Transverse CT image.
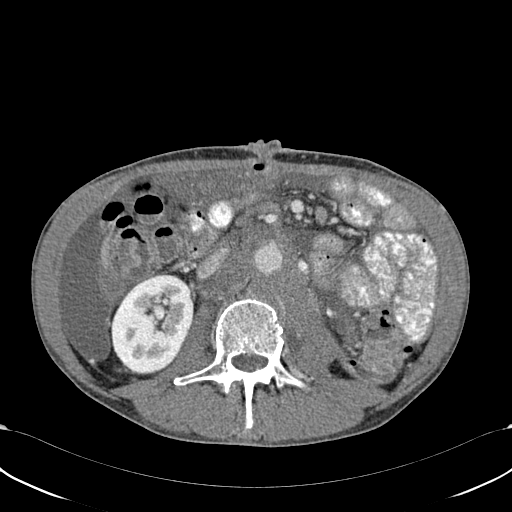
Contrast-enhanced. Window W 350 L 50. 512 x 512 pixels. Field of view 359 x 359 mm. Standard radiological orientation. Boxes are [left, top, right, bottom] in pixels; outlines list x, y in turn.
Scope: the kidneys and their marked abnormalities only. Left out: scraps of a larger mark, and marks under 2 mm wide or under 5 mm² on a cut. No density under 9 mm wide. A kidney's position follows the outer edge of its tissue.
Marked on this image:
The right renal parenchyma is at [110, 273, 195, 376]. There is no left kidney.
No focal abnormality is recorded in the right kidney on this cut.